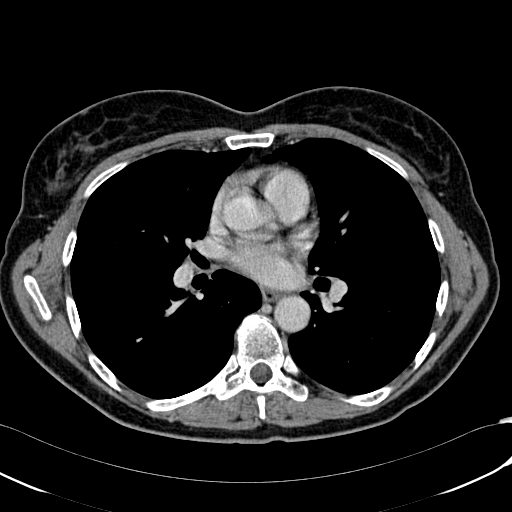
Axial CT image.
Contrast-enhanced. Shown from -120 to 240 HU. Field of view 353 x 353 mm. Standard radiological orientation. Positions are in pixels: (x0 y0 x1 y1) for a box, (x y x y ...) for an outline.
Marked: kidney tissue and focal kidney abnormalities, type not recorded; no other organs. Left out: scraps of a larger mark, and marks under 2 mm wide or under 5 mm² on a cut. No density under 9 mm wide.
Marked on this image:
No kidney is on this slice, which lies roughly 13 cm above the level of the kidneys.